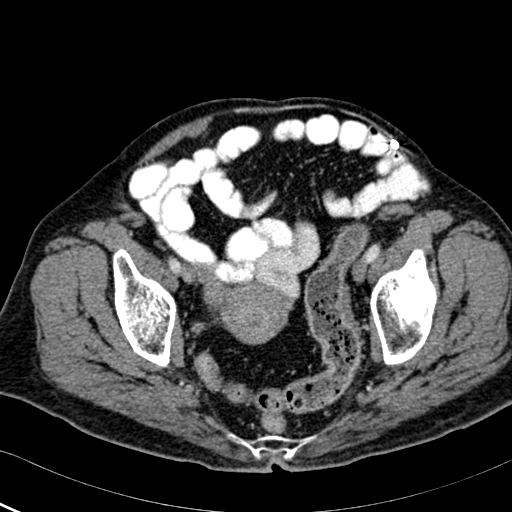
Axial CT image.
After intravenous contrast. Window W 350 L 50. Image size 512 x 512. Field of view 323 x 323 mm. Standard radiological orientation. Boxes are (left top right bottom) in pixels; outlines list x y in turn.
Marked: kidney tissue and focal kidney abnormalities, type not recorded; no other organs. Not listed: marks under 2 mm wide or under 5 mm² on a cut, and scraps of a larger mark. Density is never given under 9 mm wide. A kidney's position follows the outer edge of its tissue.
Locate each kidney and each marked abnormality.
The slice lies below the level of the kidneys, by roughly 13 cm; no kidney tissue is cut.